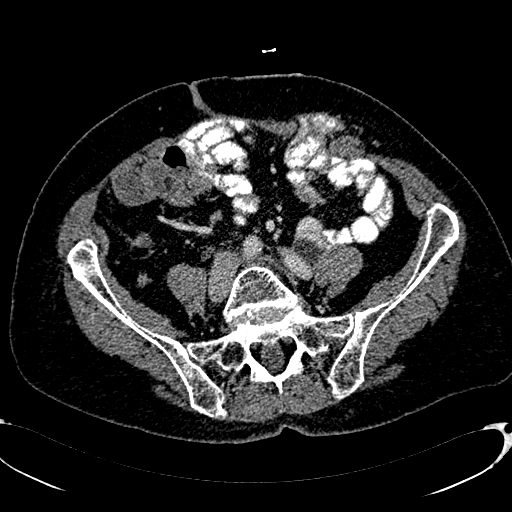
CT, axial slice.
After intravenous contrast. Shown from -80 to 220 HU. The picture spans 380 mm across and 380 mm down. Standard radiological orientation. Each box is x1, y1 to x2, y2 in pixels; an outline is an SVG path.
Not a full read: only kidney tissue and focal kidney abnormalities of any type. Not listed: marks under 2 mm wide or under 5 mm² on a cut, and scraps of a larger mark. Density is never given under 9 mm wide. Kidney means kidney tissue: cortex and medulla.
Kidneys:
The slice lies below the level of the kidneys, by less than 3 cm; no kidney tissue is cut.